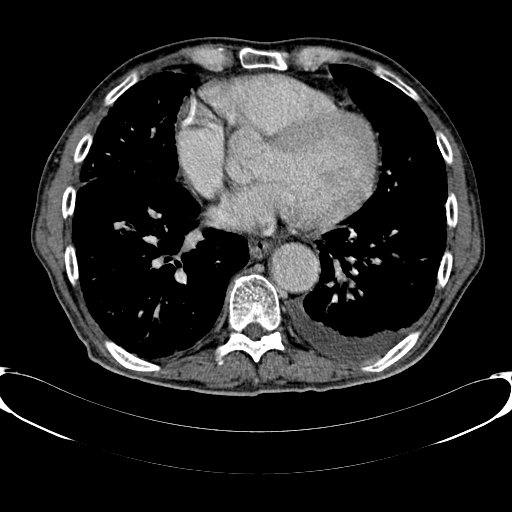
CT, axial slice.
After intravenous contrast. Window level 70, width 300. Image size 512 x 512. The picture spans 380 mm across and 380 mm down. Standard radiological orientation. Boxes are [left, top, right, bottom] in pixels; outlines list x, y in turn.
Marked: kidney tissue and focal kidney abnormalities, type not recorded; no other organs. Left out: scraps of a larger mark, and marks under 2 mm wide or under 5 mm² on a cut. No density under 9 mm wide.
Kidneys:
The slice lies above the level of the kidneys, by roughly 8 cm; no kidney tissue is cut.